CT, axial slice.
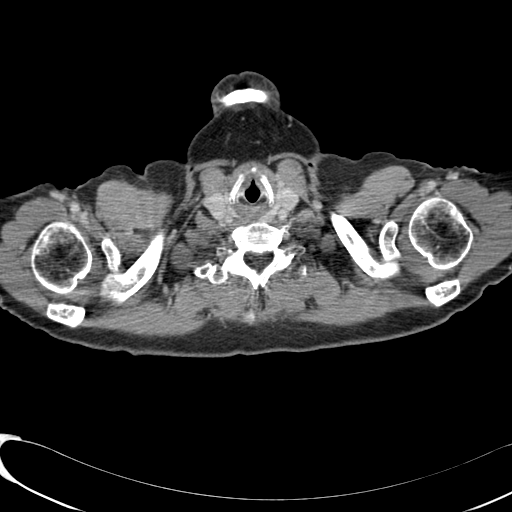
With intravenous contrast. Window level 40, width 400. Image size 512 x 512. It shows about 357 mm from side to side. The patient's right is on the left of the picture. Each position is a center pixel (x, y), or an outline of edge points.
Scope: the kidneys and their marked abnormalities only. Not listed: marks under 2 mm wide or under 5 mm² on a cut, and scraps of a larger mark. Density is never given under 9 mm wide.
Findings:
This slice is about 27 cm above the level of the kidneys and shows no kidney.